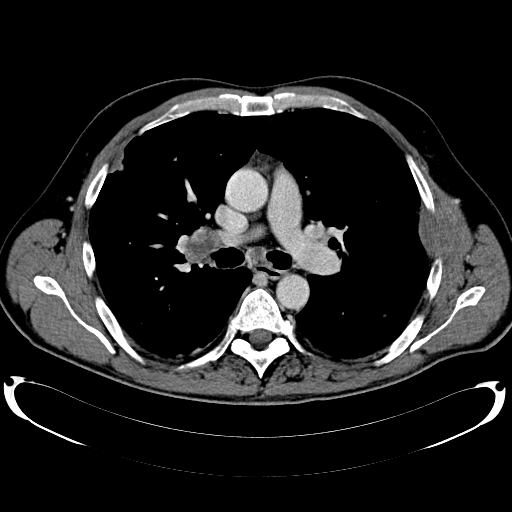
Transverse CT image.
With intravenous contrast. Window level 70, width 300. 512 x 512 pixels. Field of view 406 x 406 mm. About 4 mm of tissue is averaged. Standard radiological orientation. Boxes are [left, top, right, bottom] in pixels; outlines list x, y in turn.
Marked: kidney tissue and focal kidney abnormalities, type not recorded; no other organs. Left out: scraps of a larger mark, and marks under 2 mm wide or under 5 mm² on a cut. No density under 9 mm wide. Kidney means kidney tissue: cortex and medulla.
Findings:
The slice lies above the level of the kidneys, by roughly 17 cm; no kidney tissue is cut.